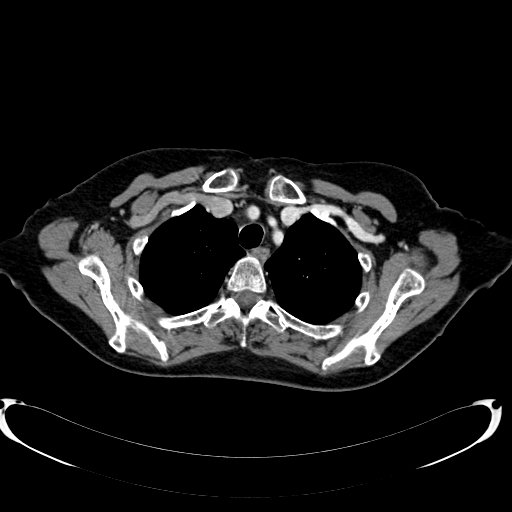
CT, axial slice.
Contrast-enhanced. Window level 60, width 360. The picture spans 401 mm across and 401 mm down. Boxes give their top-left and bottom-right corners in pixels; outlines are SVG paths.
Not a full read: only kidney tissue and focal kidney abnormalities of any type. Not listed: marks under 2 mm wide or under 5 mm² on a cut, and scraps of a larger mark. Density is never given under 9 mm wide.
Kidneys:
This slice is roughly 20 cm above the level of the kidneys and shows no kidney.